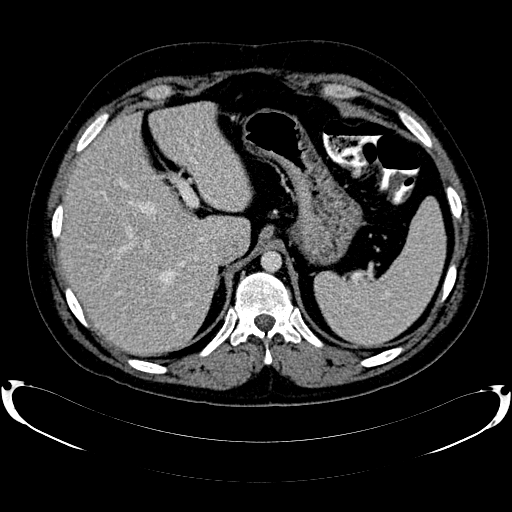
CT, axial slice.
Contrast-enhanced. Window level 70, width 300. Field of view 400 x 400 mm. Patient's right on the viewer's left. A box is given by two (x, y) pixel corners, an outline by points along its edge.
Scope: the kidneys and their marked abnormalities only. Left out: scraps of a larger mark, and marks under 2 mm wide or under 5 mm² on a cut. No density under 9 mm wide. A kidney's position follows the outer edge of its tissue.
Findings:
The slice lies above the level of the kidneys, by roughly 4 cm; no kidney tissue is cut.